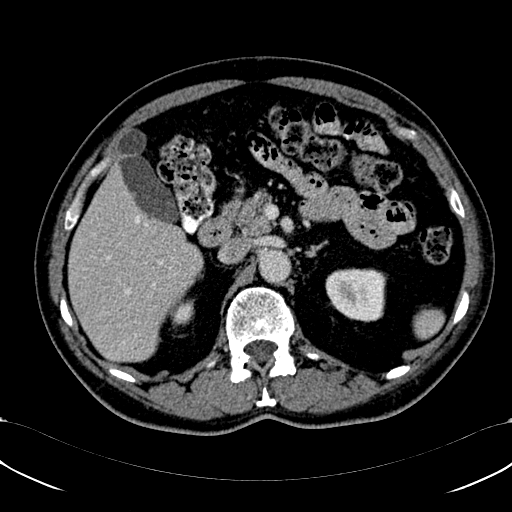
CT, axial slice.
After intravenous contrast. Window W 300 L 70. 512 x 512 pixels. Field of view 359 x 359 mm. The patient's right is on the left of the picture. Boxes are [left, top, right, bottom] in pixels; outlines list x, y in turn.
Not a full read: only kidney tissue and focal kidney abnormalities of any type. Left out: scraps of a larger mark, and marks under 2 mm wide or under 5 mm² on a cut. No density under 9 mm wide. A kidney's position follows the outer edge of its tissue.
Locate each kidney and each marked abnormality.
Right kidney [171, 297, 197, 326], cut through its upper pole. Left kidney [325, 268, 387, 323], cut through its upper pole.
No focal abnormality is recorded in either kidney on this cut.